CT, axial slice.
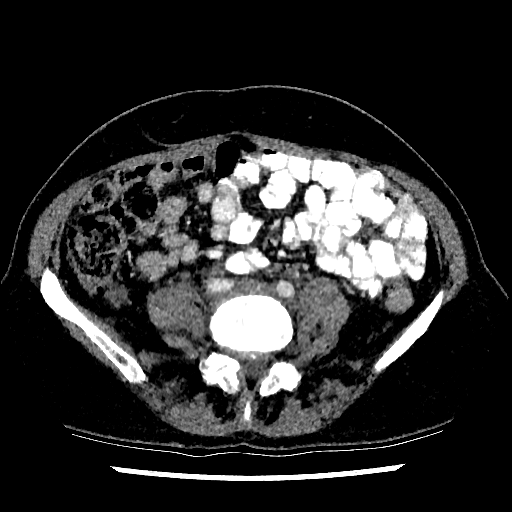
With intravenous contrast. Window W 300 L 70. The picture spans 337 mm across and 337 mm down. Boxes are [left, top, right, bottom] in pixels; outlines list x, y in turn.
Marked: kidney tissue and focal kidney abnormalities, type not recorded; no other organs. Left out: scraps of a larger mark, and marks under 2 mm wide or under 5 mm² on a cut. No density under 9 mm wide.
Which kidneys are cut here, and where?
No kidney is on this slice, which lies about 3 cm below the level of the kidneys.
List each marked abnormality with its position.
None.